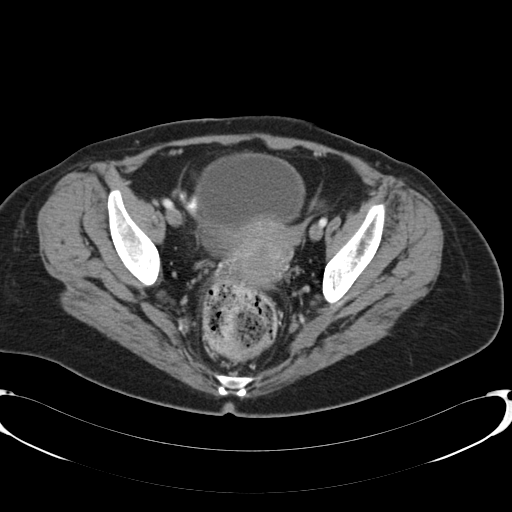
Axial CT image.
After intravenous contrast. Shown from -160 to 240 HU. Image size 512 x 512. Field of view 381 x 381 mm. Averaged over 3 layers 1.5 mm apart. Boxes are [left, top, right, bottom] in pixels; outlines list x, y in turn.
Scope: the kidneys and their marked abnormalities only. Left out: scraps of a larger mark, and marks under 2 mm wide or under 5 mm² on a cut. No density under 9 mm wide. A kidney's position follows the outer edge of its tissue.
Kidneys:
No kidney is on this slice, which lies roughly 12 cm below the level of the kidneys.